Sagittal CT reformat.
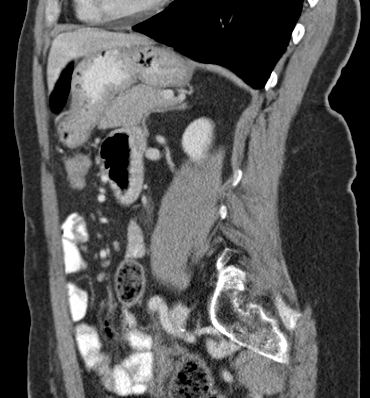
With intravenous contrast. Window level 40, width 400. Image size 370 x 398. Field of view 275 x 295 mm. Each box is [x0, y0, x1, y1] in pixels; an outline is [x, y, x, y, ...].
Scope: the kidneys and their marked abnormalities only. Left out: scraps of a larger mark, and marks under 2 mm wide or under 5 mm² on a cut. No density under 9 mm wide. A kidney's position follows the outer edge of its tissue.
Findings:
Left kidney [180, 116, 215, 160].
No focal abnormality is marked in the left kidney on this image.